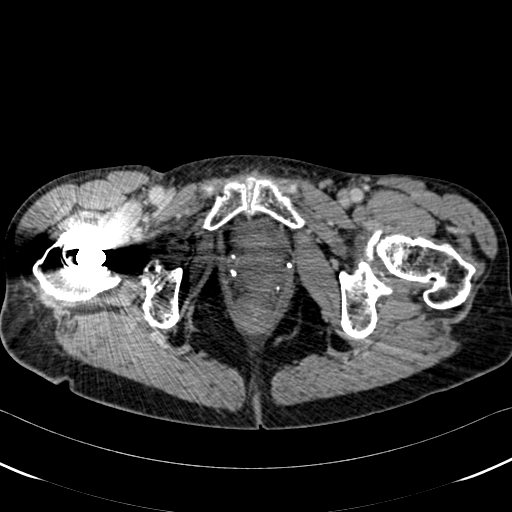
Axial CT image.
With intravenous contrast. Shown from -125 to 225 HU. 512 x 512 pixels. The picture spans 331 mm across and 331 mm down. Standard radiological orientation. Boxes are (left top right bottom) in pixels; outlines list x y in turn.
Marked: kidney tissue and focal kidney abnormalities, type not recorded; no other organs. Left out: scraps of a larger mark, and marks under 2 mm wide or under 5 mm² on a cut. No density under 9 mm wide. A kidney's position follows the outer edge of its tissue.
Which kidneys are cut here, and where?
The slice lies below the level of the kidneys, by about 13 cm; no kidney tissue is cut.
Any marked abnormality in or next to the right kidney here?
No.
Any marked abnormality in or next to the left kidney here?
No.